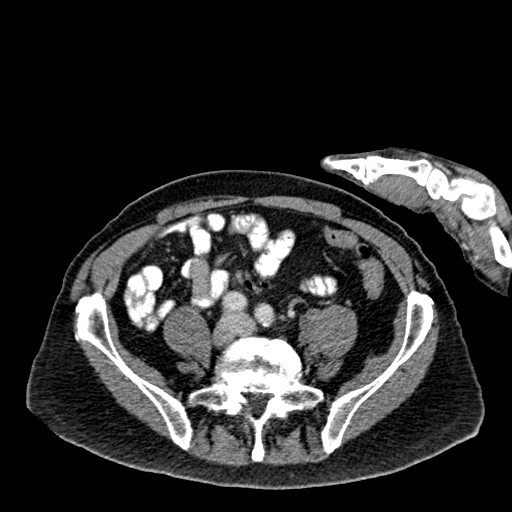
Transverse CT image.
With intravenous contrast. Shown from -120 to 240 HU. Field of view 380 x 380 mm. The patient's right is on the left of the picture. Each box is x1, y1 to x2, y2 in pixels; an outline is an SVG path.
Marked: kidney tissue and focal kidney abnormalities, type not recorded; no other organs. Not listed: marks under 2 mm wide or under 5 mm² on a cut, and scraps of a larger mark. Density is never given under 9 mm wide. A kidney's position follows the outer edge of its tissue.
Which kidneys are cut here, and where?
The slice lies below the level of the kidney, by about 4 cm; no kidney tissue is cut.
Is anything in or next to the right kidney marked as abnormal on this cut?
No.
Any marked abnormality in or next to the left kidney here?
No.